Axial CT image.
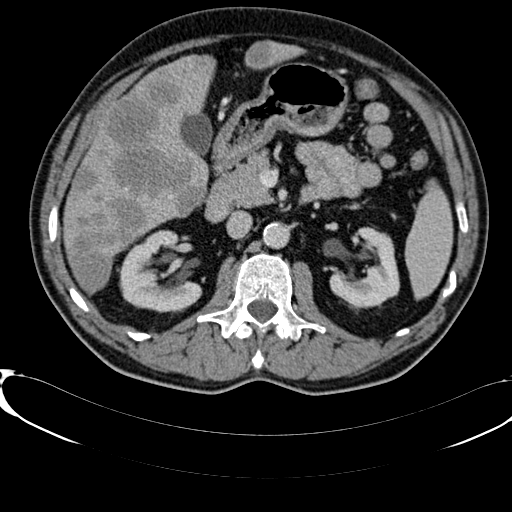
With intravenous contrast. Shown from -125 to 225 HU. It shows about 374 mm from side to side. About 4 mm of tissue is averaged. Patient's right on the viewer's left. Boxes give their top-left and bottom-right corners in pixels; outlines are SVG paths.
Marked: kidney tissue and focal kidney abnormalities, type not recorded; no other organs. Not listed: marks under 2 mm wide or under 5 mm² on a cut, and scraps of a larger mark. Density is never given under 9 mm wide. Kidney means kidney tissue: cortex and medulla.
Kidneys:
Right kidney x1=120 y1=228 x2=202 y2=313, cut through its interpolar region. Left kidney x1=328 y1=225 x2=402 y2=310, cut through its interpolar region.
No focal abnormality is recorded in the right kidney on this cut.